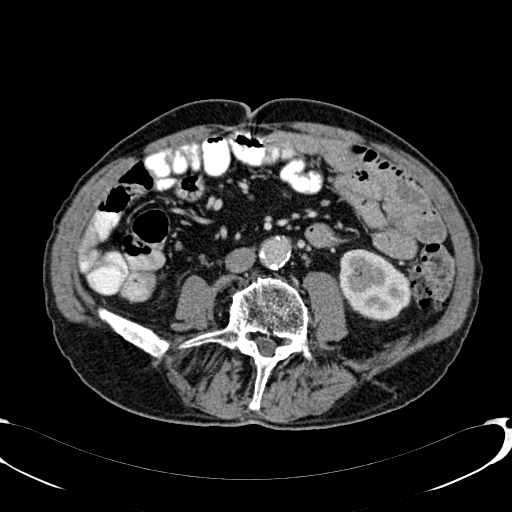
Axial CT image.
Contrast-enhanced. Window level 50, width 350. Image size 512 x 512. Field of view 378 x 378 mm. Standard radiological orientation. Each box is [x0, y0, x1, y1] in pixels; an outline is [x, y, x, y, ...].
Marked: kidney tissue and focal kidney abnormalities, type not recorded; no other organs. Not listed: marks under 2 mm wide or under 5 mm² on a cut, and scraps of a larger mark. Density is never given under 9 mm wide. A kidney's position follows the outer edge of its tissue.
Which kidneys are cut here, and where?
The right kidney ends at about this level. Left kidney tissue: [338, 247, 412, 323], cut through its lower third.
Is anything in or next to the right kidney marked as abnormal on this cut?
No.
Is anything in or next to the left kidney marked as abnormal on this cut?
None to list on this cut.